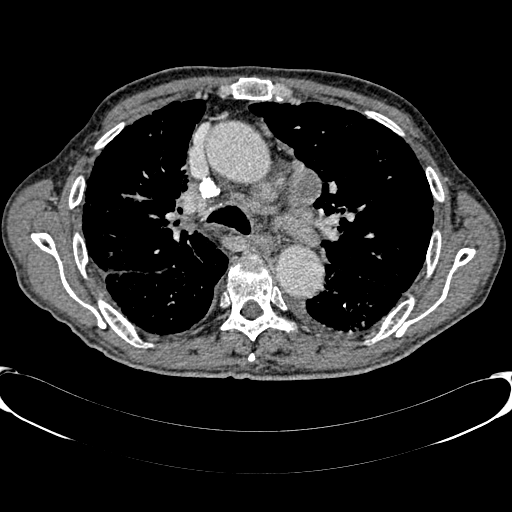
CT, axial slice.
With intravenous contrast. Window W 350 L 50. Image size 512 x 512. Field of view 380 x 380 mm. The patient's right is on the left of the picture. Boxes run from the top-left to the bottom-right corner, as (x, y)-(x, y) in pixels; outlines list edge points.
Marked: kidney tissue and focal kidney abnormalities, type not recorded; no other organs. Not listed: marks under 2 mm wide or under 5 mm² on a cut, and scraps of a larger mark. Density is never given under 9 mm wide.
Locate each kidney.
This slice is about 17 cm above the level of the kidneys and shows no kidney.
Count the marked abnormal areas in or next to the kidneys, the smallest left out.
None.